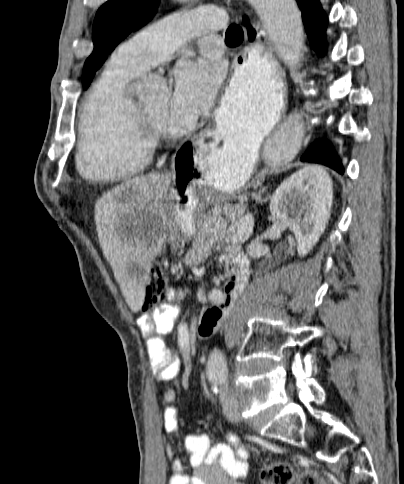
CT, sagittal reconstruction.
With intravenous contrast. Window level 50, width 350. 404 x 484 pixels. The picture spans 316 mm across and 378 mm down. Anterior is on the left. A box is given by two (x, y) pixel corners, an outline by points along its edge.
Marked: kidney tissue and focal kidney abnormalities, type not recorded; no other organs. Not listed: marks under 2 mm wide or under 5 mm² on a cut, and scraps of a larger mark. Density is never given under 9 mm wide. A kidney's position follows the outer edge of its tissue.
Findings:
The left renal parenchyma is at (268, 165)-(334, 257).
The left kidney shows no marked focal abnormality here.